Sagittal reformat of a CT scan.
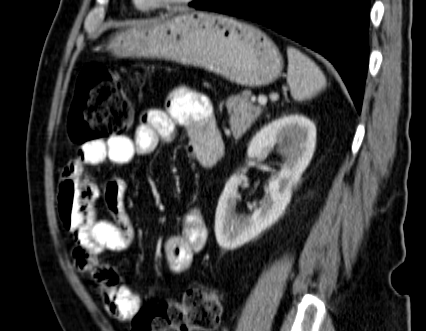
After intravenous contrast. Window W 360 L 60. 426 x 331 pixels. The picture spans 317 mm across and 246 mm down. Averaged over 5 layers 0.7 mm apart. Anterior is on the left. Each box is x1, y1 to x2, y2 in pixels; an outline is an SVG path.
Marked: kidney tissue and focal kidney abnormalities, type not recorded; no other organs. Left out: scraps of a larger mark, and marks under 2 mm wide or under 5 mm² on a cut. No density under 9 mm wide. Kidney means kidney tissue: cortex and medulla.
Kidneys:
Left kidney x1=212 y1=112 x2=318 y2=252.
No focal abnormality is marked in the left kidney on this image.